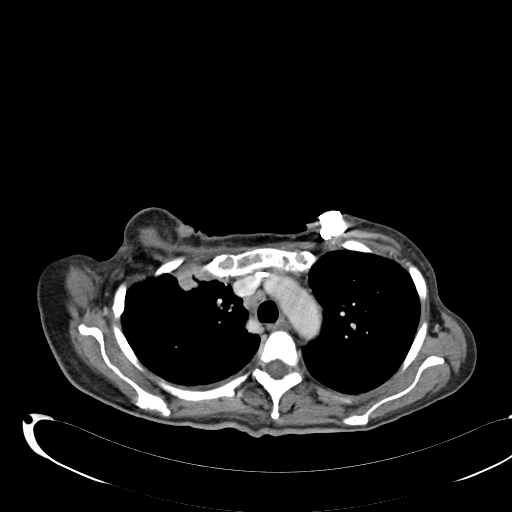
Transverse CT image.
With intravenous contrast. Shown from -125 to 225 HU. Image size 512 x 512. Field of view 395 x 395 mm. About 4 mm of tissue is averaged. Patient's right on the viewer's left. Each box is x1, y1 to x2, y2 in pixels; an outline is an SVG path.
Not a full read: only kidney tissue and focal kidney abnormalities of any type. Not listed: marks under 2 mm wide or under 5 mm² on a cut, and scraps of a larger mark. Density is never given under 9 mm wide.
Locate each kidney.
No kidney is on this slice, which lies roughly 16 cm above the level of the kidneys.
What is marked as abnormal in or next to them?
None.